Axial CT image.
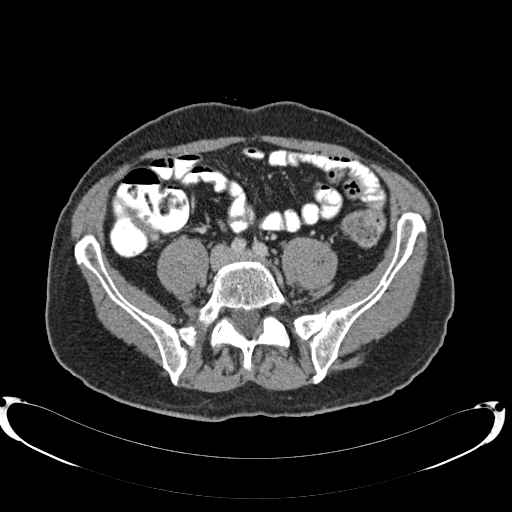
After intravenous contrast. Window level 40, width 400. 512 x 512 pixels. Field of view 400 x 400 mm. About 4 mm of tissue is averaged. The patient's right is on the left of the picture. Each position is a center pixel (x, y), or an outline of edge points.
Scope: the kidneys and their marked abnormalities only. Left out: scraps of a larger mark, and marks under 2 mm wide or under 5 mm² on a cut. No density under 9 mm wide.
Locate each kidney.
No kidney is on this slice, which lies roughly 5 cm below the level of the kidneys.
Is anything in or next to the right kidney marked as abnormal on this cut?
No.
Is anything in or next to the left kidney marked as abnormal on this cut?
No.